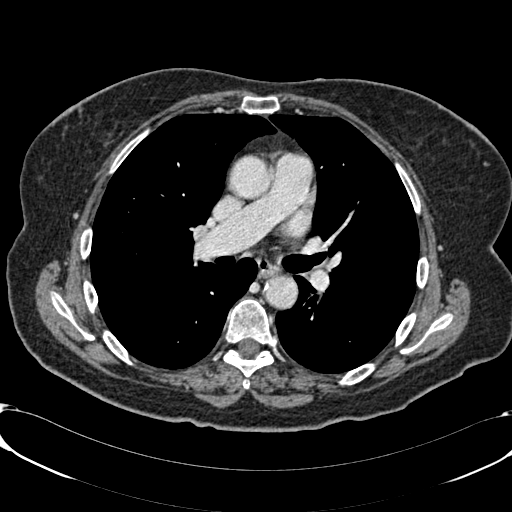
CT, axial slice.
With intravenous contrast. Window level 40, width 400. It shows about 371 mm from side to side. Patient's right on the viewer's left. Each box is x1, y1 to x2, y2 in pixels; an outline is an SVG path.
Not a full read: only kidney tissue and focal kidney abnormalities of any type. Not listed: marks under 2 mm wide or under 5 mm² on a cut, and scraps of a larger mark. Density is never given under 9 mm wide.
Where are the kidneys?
The slice lies above the level of the kidneys, by roughly 12 cm; no kidney tissue is cut.
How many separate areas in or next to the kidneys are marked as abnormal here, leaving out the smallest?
None.